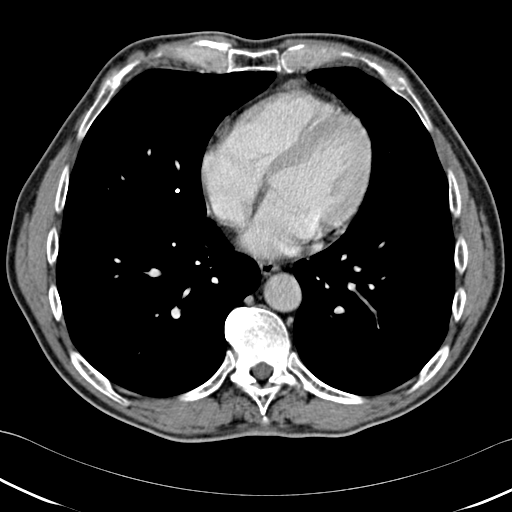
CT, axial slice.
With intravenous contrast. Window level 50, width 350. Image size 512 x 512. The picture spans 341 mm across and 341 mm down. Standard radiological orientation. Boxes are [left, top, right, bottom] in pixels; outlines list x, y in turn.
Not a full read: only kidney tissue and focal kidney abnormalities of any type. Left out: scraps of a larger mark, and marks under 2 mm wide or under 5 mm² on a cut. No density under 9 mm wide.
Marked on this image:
This slice is about 7 cm above the level of the kidneys and shows no kidney.